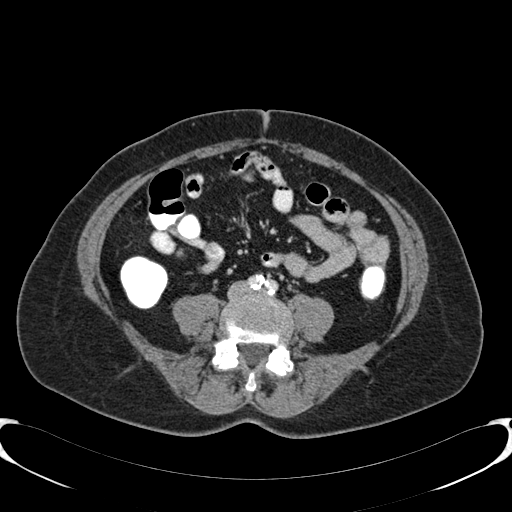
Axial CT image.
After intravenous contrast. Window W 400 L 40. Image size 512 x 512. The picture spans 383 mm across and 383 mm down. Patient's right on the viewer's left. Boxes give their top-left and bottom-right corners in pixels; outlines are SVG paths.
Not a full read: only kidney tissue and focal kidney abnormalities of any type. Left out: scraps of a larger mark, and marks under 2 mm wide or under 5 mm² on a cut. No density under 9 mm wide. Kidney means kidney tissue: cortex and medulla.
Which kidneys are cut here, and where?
No kidney is on this slice, which lies less than 3 cm below the level of the kidneys.
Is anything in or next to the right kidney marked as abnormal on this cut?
No.
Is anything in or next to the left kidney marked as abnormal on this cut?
No.